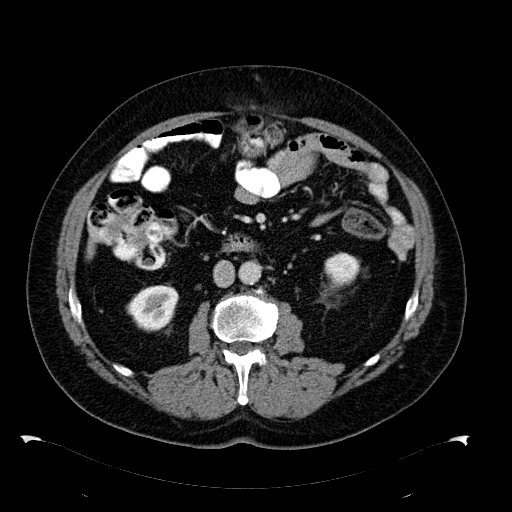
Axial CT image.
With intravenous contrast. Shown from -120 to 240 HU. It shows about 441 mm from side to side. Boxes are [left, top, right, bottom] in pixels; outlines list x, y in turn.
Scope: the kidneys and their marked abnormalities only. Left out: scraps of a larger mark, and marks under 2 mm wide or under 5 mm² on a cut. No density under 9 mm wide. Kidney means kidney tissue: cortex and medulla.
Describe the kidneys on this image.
Right kidney [127, 284, 180, 332], cut through its lower pole. The left renal parenchyma is at [323, 251, 361, 289]; the slice crosses its lower pole.
No lesion is recorded in either kidney on this cut.